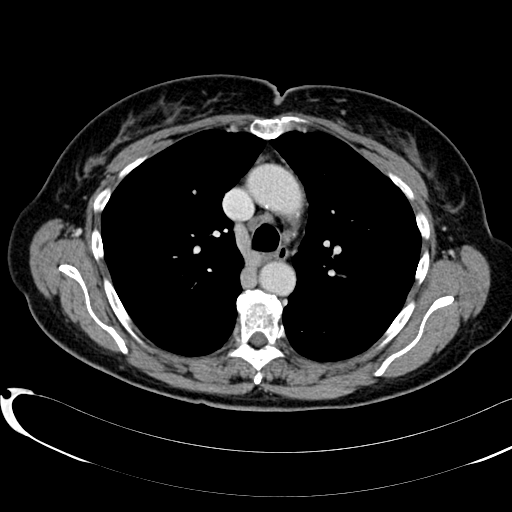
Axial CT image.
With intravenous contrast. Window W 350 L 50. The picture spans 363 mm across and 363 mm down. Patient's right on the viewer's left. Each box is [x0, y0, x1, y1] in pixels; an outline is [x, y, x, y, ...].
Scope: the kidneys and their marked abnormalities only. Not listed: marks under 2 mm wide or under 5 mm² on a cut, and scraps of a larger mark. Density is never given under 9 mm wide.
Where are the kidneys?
The slice lies above the level of the kidneys, by roughly 17 cm; no kidney tissue is cut.
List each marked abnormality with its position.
None.